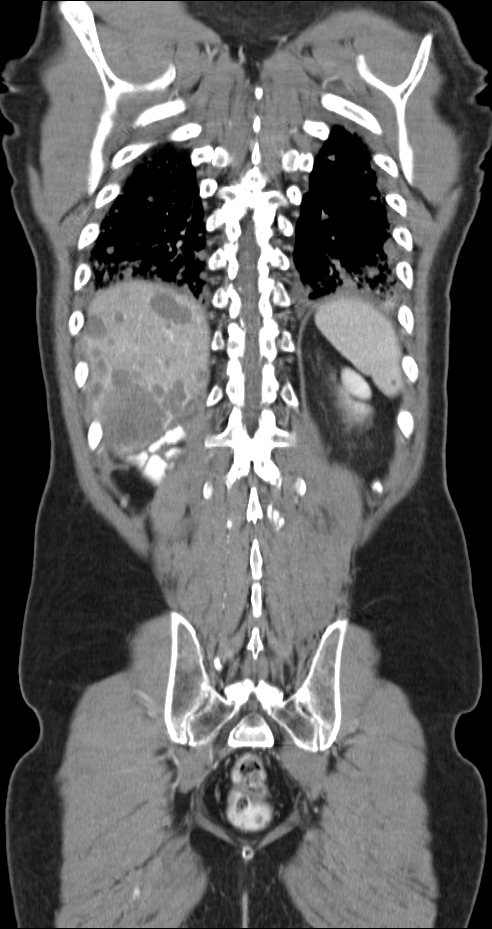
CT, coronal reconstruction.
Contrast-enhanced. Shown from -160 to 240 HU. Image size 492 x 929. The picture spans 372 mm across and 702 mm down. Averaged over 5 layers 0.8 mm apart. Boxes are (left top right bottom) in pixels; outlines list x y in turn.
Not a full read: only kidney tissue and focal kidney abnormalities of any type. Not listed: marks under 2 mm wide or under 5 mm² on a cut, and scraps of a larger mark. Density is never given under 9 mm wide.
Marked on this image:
The right kidney is not seen on this cut. Left kidney tissue: (339 367 372 421).
No focal abnormality is marked in the left kidney on this image.